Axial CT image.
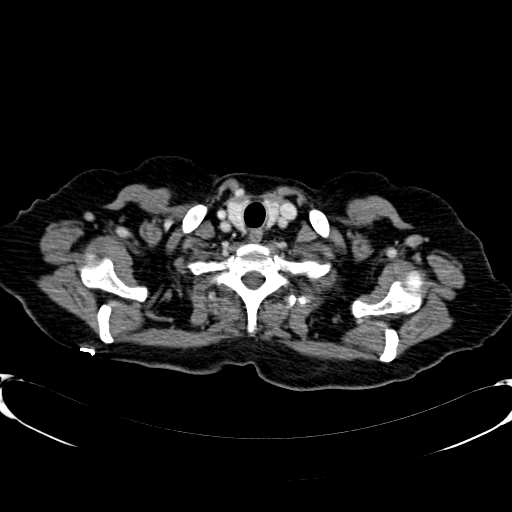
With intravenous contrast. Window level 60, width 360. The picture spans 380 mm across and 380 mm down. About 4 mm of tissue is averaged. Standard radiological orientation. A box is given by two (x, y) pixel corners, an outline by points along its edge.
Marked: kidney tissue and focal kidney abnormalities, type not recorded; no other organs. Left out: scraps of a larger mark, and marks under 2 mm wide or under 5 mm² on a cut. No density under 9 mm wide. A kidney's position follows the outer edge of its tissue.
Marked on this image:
No kidney is on this slice, which lies roughly 30 cm above the level of the kidney.